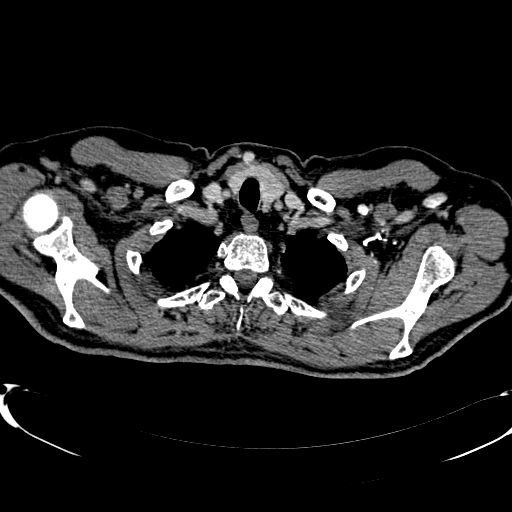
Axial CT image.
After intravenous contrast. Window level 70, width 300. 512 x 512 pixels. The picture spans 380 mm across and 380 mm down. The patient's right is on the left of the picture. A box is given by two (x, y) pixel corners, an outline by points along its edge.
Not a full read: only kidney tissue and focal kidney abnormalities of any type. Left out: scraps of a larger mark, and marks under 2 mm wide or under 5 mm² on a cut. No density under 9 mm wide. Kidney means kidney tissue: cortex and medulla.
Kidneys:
The slice lies above the level of the kidney, by roughly 30 cm; no kidney tissue is cut.